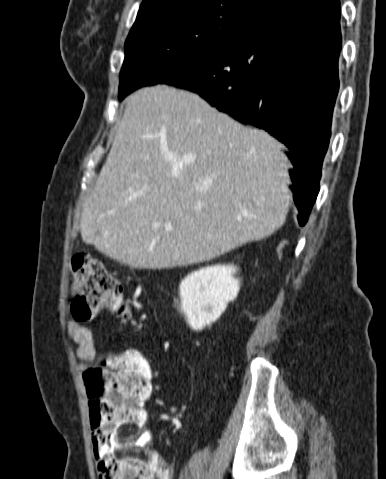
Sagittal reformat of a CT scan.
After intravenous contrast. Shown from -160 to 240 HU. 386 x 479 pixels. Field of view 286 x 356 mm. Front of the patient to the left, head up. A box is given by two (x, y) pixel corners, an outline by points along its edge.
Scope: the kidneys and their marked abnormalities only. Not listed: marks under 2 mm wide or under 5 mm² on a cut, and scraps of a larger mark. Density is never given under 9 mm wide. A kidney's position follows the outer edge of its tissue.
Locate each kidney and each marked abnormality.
Right kidney tissue: (177, 261)-(242, 332).
No focal abnormality is recorded in the right kidney on this cut.